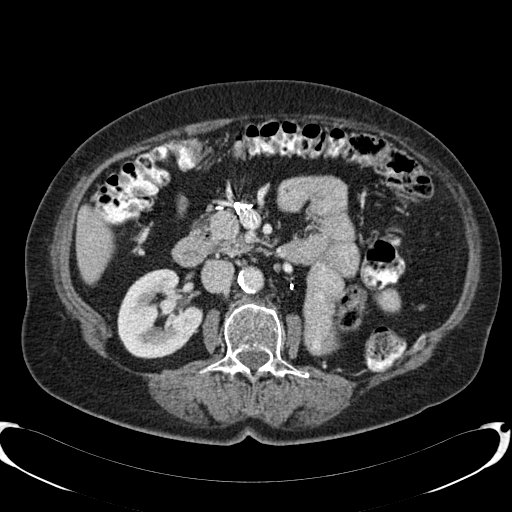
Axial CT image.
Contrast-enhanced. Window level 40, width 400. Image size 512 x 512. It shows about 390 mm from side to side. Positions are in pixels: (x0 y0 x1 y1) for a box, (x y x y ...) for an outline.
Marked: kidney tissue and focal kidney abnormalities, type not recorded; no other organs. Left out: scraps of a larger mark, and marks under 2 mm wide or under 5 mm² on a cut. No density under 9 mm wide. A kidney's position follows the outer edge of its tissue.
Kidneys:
Right kidney (116 267 204 360), at the level of its interpolar region. The left renal fossa holds no kidney.